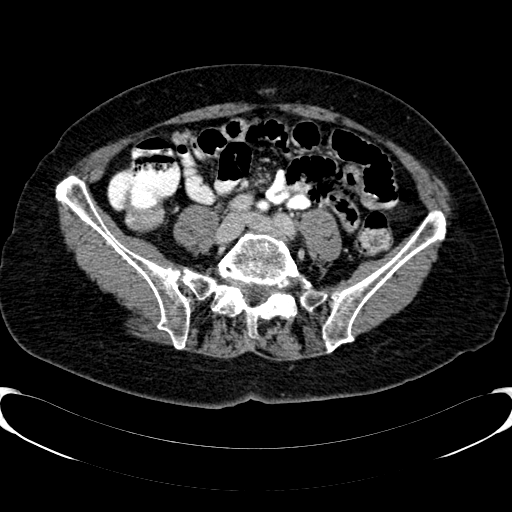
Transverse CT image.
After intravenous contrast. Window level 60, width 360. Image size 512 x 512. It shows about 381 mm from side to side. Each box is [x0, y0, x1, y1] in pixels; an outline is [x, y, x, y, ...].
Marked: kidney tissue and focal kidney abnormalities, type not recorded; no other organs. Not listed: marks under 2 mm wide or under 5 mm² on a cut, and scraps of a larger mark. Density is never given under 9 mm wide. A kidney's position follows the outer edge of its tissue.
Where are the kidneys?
No kidney is on this slice, which lies less than 3 cm below the level of the kidneys.
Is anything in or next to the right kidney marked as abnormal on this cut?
No.
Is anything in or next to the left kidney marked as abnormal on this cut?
No.